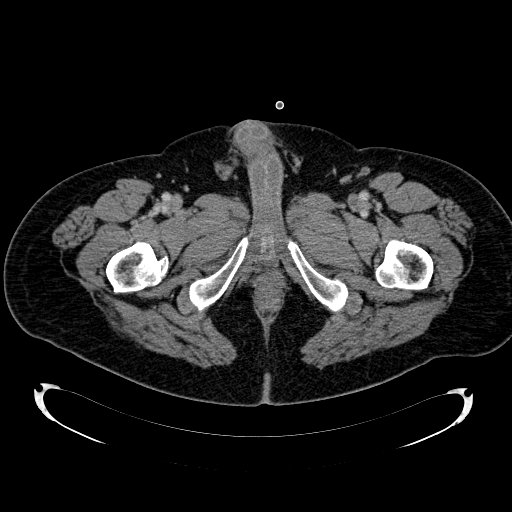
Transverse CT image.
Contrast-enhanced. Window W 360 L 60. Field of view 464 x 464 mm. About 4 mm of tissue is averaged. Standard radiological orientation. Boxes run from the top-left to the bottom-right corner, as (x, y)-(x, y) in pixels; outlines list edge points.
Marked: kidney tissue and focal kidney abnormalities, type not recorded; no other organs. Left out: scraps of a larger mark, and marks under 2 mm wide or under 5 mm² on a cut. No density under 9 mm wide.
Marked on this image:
This slice is about 25 cm below the level of the kidneys and shows no kidney.